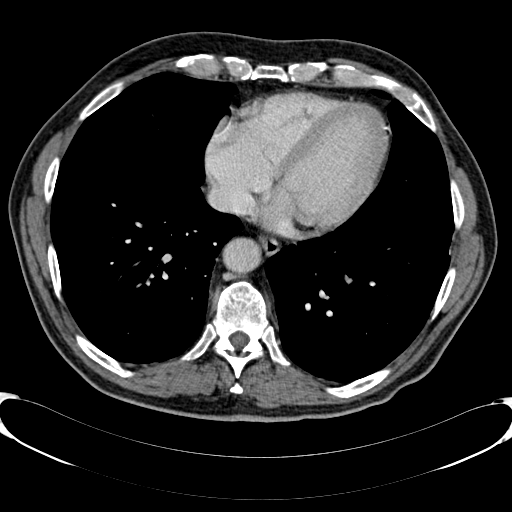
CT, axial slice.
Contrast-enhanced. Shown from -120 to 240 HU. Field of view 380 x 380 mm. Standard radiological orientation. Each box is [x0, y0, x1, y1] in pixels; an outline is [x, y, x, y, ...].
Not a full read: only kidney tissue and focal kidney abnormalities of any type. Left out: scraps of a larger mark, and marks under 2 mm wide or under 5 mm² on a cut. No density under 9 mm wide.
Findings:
No kidney is on this slice, which lies roughly 8 cm above the level of the kidneys.